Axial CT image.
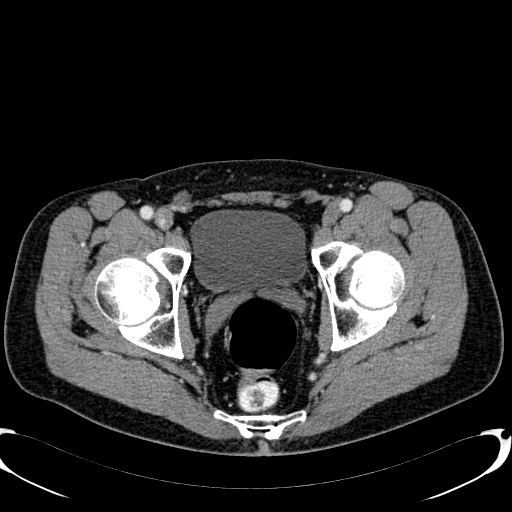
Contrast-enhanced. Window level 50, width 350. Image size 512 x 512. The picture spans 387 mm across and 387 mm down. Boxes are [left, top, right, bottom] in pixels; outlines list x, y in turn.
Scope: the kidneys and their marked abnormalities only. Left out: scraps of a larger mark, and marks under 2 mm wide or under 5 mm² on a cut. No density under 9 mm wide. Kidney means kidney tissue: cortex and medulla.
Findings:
No kidney is on this slice, which lies roughly 21 cm below the level of the kidney.